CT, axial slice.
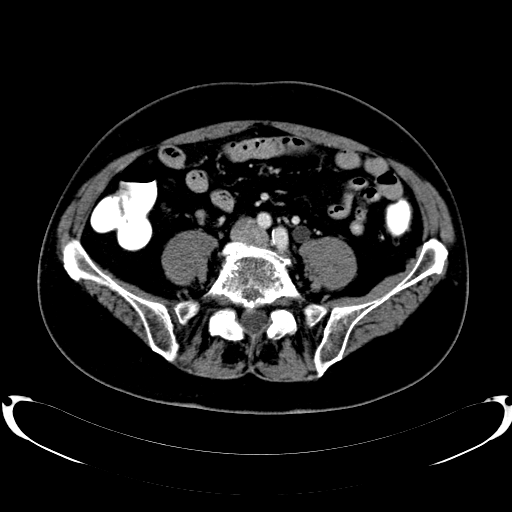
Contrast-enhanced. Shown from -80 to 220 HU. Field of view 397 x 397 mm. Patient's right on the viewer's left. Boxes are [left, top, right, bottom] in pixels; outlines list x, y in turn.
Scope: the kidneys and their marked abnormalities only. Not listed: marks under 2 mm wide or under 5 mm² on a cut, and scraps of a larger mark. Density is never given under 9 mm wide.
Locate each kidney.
No kidney is on this slice, which lies roughly 3 cm below the level of the kidneys.
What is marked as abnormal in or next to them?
None.